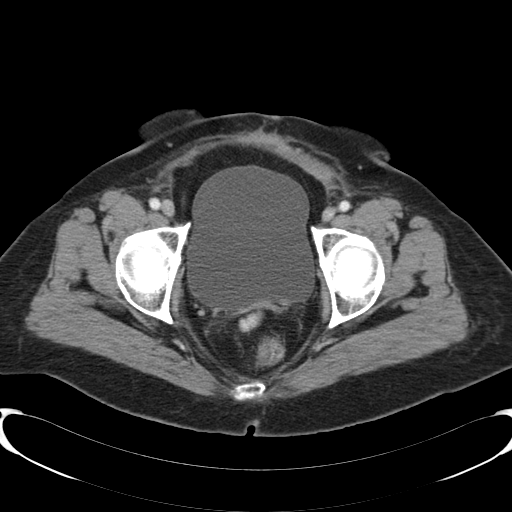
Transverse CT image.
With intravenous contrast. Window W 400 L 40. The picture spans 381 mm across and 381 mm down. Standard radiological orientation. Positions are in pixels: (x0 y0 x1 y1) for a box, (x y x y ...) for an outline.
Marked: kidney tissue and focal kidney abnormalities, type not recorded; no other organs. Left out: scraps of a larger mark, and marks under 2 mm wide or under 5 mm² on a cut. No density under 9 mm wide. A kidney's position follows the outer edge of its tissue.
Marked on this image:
No kidney is on this slice, which lies about 15 cm below the level of the kidneys.